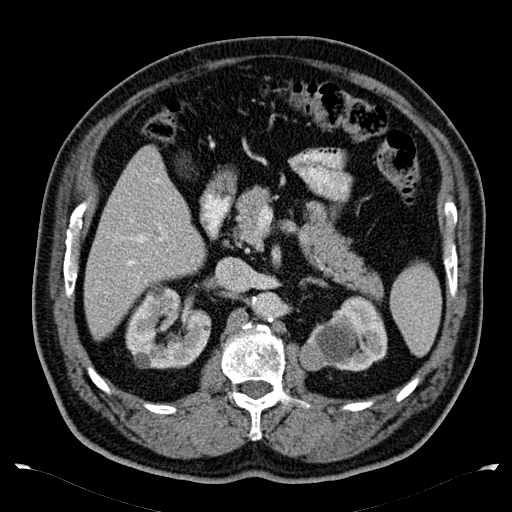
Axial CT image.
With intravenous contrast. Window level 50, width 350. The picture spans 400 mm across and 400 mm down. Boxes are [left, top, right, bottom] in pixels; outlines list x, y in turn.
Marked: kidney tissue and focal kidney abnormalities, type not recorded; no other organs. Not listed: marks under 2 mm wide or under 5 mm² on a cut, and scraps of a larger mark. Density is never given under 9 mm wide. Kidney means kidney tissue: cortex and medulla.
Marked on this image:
Right kidney tissue: outline [168, 289, 176, 293, 178, 296, 179, 311, 173, 316, 162, 317, 159, 320, 155, 336, 155, 342, 157, 345, 163, 344, 165, 346, 172, 341, 179, 340, 187, 330, 188, 317, 196, 311, 201, 311, 207, 317, 209, 316, 209, 319, 211, 321, 210, 326, 206, 325, 204, 327, 205, 330, 211, 330, 210, 337, 207, 341, 205, 348, 189, 366, 183, 368, 151, 367, 149, 355, 145, 352, 140, 352, 133, 356, 129, 349, 127, 341, 130, 319, 147, 295, 148, 294, 156, 300, 158, 300, 163, 296]. Left kidney tissue: outline [354, 298, 360, 298, 367, 301, 376, 310, 386, 333, 385, 354, 366, 369, 360, 371, 343, 370, 333, 366, 335, 363, 343, 362, 348, 357, 352, 349, 352, 340, 350, 336, 341, 327, 329, 324, 318, 334, 317, 342, 307, 343, 313, 329, 318, 324, 334, 319, 338, 315, 341, 308, 349, 300], cut through its upper pole.
Focal abnormality of the right kidney, posterolateral part, 15 x 14 mm, at [132, 351, 152, 370]; mean about 15 HU, close to water in density. The right kidney has a focal abnormality of 14 x 13 mm, anterior part, at [148, 281, 167, 301]; about 20 HU inside, hypodense to the adjacent parenchyma (95 HU). Focal abnormality of the right kidney, at [173, 349, 185, 360]; only its edge is cut here. Focal abnormality of the right kidney, medial part, 6 x 5 mm, at [203, 324, 212, 332]. 44 x 31 mm focal abnormality of the left kidney, medial part, outline [328, 324, 342, 327, 350, 335, 352, 339, 352, 350, 350, 355, 342, 363, 330, 363, 329, 365, 320, 370, 307, 370, 303, 367, 300, 361, 301, 348, 306, 343, 316, 342, 318, 333]; mean about 25 HU, lower than the kidney tissue beside it (about 75 HU).